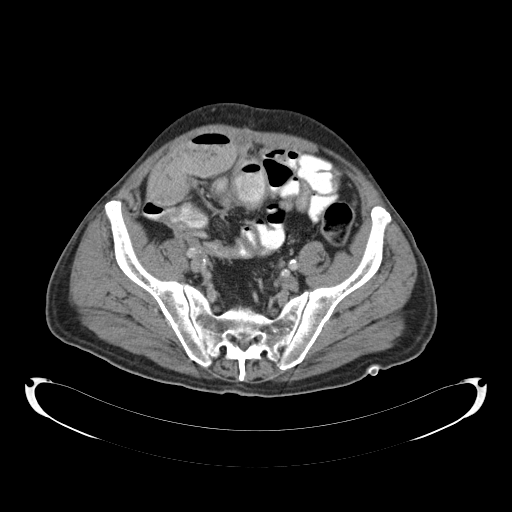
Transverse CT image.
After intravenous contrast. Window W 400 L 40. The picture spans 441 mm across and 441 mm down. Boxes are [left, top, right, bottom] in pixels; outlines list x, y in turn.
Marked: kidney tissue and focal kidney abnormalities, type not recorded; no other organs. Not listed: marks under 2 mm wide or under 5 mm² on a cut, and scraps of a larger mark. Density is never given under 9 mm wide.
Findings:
No kidney is on this slice, which lies roughly 5 cm below the level of the kidneys.